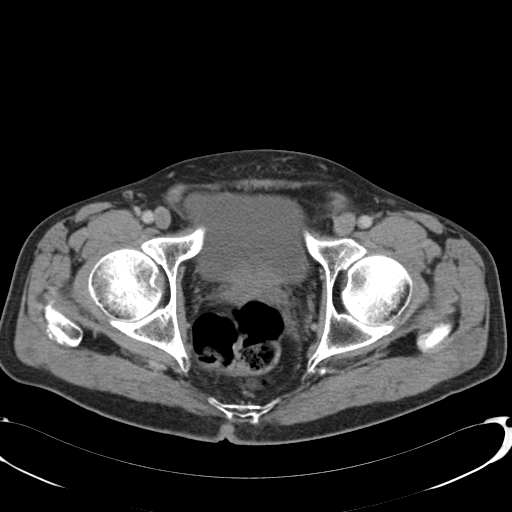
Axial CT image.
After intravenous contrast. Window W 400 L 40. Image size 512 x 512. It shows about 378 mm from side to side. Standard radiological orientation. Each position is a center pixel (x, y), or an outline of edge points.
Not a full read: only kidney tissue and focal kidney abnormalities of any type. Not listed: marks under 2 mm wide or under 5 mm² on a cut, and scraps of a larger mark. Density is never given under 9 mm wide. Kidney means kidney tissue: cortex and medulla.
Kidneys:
This slice is roughly 14 cm below the level of the kidneys and shows no kidney.